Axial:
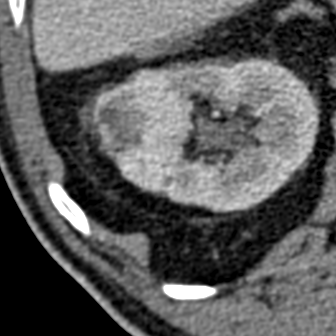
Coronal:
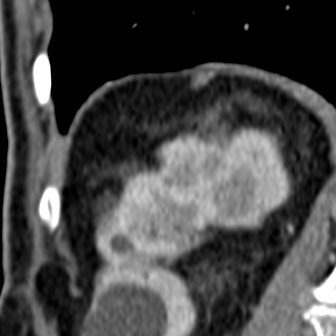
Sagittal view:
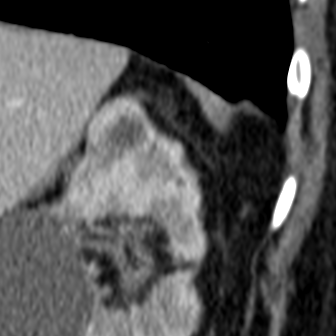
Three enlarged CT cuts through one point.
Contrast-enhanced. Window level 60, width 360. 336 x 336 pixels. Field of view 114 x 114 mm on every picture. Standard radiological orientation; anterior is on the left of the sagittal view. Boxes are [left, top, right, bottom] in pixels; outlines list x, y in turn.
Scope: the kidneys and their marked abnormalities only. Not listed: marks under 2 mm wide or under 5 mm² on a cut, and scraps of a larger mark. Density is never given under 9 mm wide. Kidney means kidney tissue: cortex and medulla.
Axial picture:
Right kidney tissue: [86, 57, 323, 213].
21 mm lesion of the right kidney, lateral part, outline [120, 91, 134, 92, 132, 95, 132, 107, 135, 109, 142, 109, 147, 114, 147, 123, 145, 125, 144, 141, 135, 147, 128, 147, 118, 152, 109, 138, 109, 128, 99, 121, 99, 109, 102, 106, 105, 106, 107, 101, 114, 94]; attenuation near 50 HU, hypodense to the adjacent parenchyma (120 HU).
Right renal lesion, at [102, 188, 121, 204]; only its edge is cut here.
Right renal lesion, at [155, 188, 172, 199]; smaller than 5 mm in this plane.
Lesion of the right kidney, at [160, 173, 174, 187]; smaller than 5 mm in this plane.
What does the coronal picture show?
Right kidney tissue: outline [238, 128, 252, 128, 270, 134, 276, 139, 283, 166, 288, 177, 288, 189, 279, 206, 268, 210, 260, 225, 253, 227, 214, 226, 208, 230, 195, 231, 184, 245, 180, 261, 168, 261, 160, 264, 179, 275, 186, 288, 192, 294, 194, 319, 187, 335, 162, 335, 170, 320, 170, 317, 161, 300, 137, 284, 114, 283, 99, 297, 95, 297, 97, 276, 103, 261, 98, 252, 99, 241, 106, 224, 113, 217, 121, 204, 135, 172, 139, 169, 155, 167, 160, 159, 157, 151, 170, 137, 176, 136, 182, 132, 205, 132, 212, 141, 223, 142, 228, 139, 228, 135, 233, 130] (partly outside the picture).
Right renal lesion, outline [111, 283, 136, 283, 148, 289, 161, 299, 170, 316, 170, 322, 162, 335, 81, 335, 84, 317, 94, 311, 97, 297]; partly outside the picture.
Lesion of the right kidney, outline [104, 192, 111, 192, 115, 194, 118, 197, 118, 202, 114, 213, 110, 220, 106, 223, 98, 224, 93, 220, 94, 215, 93, 214, 93, 205, 97, 198]; only its edge is cut here.
Lesion of the right kidney, 9 mm, outline [113, 235, 128, 235, 136, 245, 134, 251, 118, 254, 114, 253, 111, 250, 111, 236].
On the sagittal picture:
Right kidney tissue: in two parts, outline [124, 93, 145, 93, 149, 95, 144, 109, 145, 113, 181, 141, 187, 153, 185, 157, 187, 161, 199, 174, 200, 180, 197, 185, 202, 193, 200, 201, 200, 214, 204, 222, 207, 236, 206, 250, 199, 262, 188, 263, 167, 260, 169, 252, 168, 233, 160, 230, 155, 223, 142, 217, 105, 216, 97, 221, 88, 231, 66, 230, 61, 224, 57, 210, 63, 197, 63, 192, 83, 153, 86, 144, 85, 140, 94, 116, 104, 103, 111, 98] and outline [189, 265, 192, 267, 195, 276, 194, 282, 200, 303, 199, 313, 197, 315, 173, 315, 171, 318, 176, 323, 183, 323, 191, 318, 196, 319, 197, 324, 192, 335, 85, 335, 93, 307, 92, 289, 95, 285, 94, 282, 98, 281, 109, 294, 103, 303, 105, 305, 113, 310, 125, 310, 145, 301, 162, 275] (partly outside the picture).
Lesion of the right kidney, outline [54, 199, 58, 201, 58, 213, 61, 218, 61, 223, 65, 228, 68, 230, 86, 232, 78, 239, 74, 246, 83, 266, 95, 286, 92, 290, 94, 298, 93, 309, 85, 335, 0, 335, 0, 215, 11, 208, 34, 208]; cut off by the picture's edge.
Lesion of the right kidney, outline [125, 113, 133, 113, 142, 122, 143, 127, 146, 131, 146, 140, 141, 145, 125, 154, 113, 154, 111, 153, 110, 148, 106, 148, 102, 145, 101, 139, 104, 134, 112, 128]; only its edge is cut here.
Right renal lesion, at [168, 312, 202, 326]; only its edge is cut here.